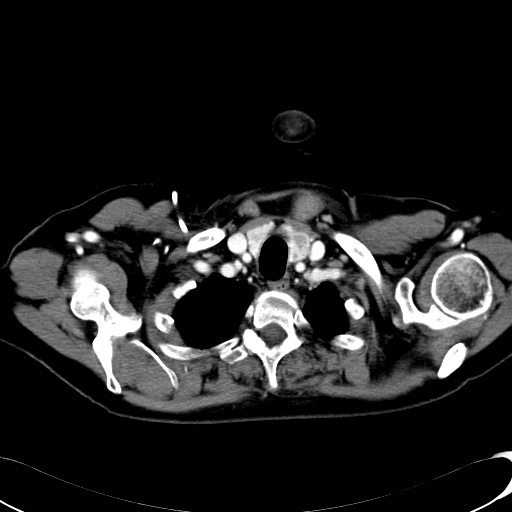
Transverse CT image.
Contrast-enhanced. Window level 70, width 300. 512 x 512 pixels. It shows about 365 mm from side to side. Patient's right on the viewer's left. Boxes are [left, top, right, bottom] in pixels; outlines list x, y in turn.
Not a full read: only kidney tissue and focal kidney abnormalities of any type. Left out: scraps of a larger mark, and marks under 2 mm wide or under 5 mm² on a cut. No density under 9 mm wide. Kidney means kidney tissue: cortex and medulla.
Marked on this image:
No kidney is on this slice, which lies roughly 23 cm above the level of the kidneys.